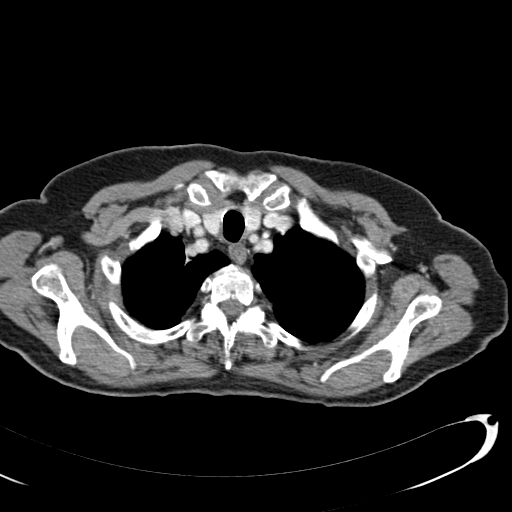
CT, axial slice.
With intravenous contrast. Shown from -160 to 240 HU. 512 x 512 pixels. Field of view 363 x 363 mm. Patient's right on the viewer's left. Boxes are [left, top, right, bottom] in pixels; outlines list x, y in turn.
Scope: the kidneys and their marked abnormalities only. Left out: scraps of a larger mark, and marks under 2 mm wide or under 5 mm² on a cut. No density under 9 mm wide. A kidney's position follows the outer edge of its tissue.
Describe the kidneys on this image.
No kidney is on this slice, which lies about 24 cm above the level of the kidneys.